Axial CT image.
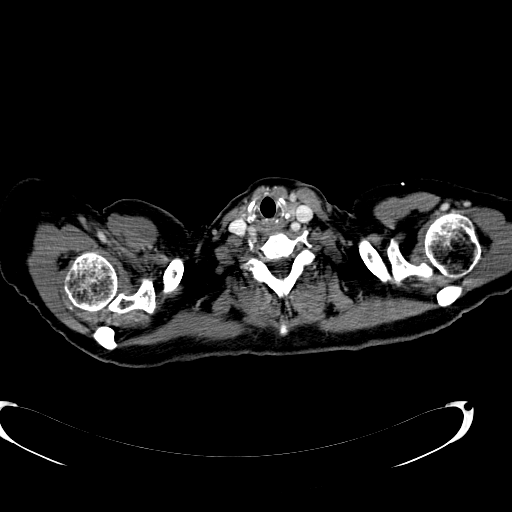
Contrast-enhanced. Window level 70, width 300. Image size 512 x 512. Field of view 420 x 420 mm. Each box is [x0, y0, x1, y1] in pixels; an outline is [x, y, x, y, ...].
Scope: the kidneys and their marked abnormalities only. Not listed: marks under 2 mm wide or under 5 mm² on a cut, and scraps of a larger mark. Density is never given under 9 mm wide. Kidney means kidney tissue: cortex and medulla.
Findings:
This slice is about 26 cm above the level of the kidneys and shows no kidney.